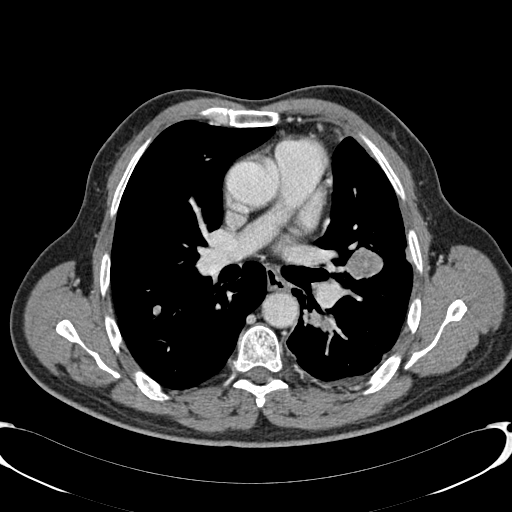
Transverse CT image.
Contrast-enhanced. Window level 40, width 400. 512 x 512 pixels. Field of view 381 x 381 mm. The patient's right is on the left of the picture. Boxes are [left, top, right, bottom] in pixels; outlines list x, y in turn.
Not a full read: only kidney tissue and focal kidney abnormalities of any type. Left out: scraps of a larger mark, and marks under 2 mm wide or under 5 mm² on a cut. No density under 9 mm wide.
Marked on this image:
This slice is about 16 cm above the level of the kidneys and shows no kidney.